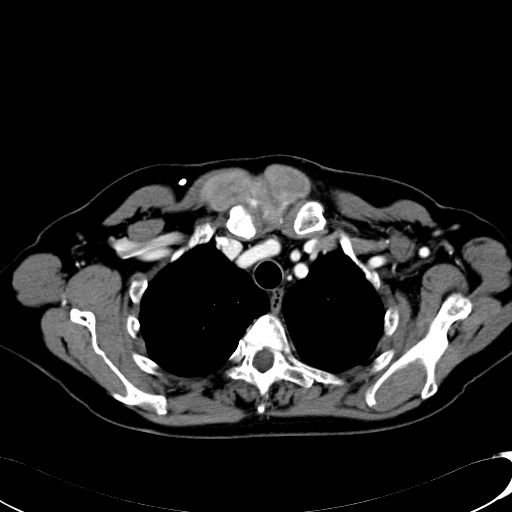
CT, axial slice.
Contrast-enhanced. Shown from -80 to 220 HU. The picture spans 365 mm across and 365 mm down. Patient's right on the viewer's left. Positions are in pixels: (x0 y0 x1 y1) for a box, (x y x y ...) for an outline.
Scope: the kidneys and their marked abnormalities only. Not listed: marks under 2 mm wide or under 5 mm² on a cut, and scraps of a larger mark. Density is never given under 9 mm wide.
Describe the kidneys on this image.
The slice lies above the level of the kidneys, by roughly 20 cm; no kidney tissue is cut.